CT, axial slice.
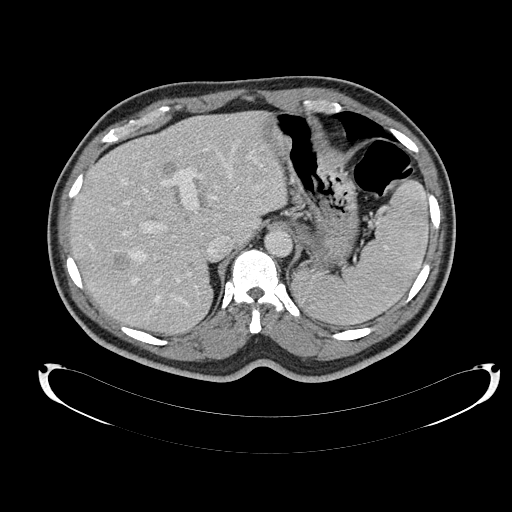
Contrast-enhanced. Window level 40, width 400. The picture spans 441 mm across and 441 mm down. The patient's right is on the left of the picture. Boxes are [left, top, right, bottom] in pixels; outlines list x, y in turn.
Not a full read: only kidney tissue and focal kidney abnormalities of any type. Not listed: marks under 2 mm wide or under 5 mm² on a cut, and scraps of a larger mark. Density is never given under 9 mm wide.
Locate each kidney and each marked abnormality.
This slice is less than 3 cm above the level of the kidneys and shows no kidney.